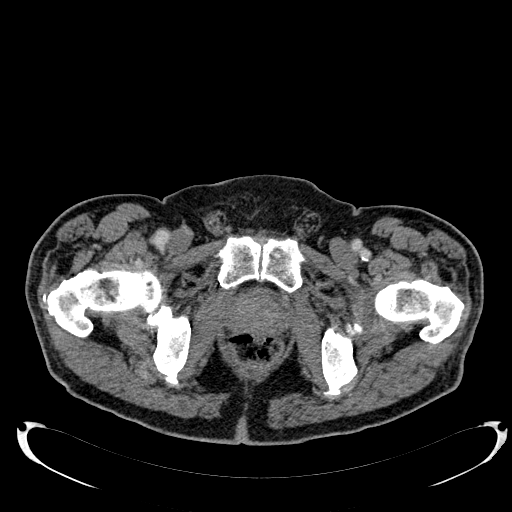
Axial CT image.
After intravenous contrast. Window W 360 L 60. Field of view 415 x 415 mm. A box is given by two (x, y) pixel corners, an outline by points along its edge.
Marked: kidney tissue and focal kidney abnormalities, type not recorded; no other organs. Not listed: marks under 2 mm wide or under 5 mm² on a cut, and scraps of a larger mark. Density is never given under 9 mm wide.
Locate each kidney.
No kidney is on this slice, which lies roughly 19 cm below the level of the kidneys.
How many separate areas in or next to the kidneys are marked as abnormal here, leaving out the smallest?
None.